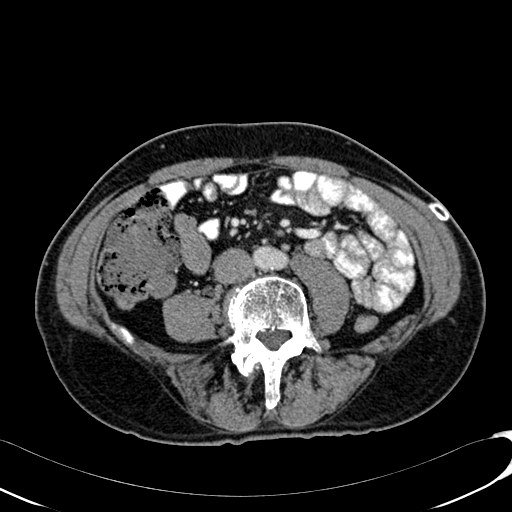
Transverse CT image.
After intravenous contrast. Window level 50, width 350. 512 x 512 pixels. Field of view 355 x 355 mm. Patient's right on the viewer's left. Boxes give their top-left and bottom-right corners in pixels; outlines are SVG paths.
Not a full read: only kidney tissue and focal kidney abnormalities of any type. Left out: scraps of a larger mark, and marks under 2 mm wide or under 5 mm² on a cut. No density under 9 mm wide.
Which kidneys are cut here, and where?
This slice is less than 3 cm below the level of the kidneys and shows no kidney.
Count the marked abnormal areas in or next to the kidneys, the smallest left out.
None.